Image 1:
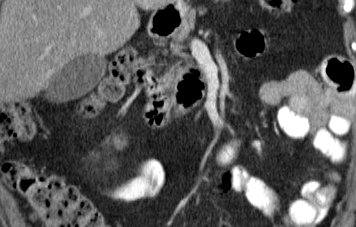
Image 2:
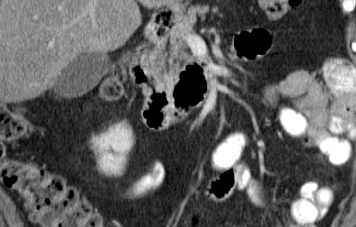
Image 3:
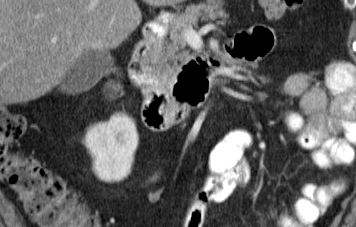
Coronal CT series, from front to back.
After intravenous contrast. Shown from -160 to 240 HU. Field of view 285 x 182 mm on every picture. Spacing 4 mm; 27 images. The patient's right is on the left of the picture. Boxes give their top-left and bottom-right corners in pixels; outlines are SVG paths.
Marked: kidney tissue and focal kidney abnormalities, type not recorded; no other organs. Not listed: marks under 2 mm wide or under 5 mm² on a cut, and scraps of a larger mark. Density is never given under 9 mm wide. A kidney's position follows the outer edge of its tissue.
Right kidney: first seen on image 2. On image 3, right kidney x1=83 y1=114 x2=140 y2=182. Images 1 to 3: no focal lesion recorded.
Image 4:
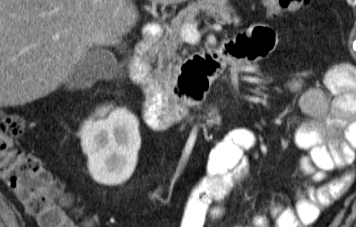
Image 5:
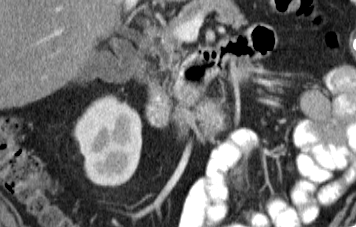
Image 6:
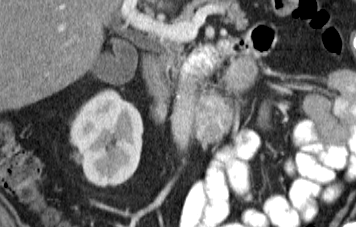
On image 5, right kidney x1=75 y1=96 x2=143 y2=189. Images 4 to 6: no focal lesion recorded.
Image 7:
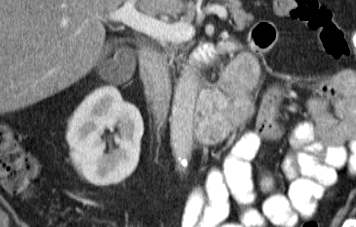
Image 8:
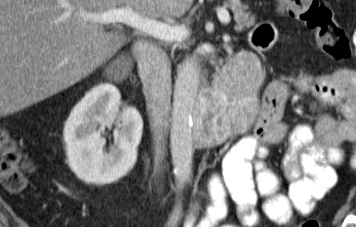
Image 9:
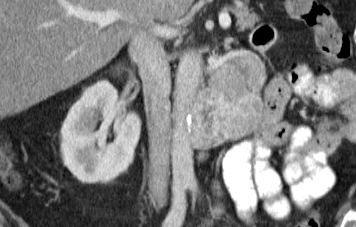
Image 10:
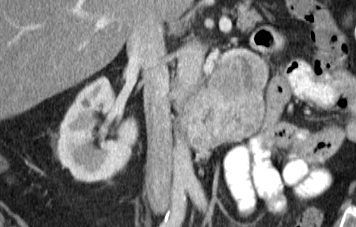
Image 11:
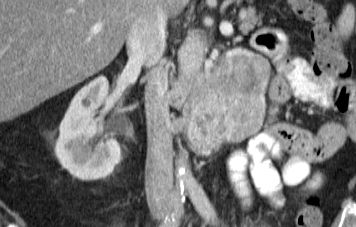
On image 10, right kidney x1=55 y1=75 x2=138 y2=183. 8 x 8 mm focal lesion of the right kidney, on images 10 to 11, widest on image 10 at x1=81 y1=97 x2=92 y2=109.
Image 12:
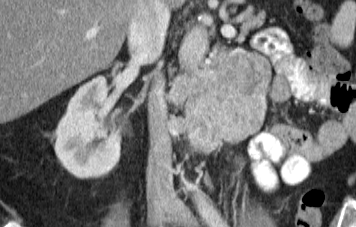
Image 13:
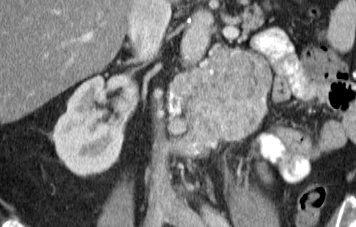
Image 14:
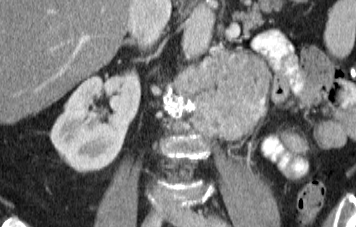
Image 12: right kidney x1=54 y1=73 x2=121 y2=180.
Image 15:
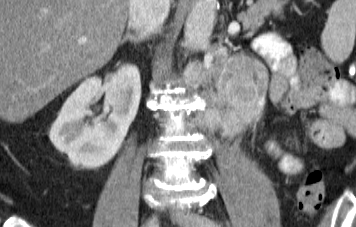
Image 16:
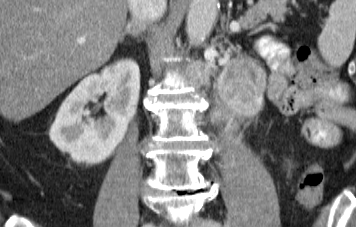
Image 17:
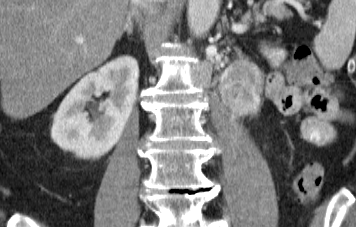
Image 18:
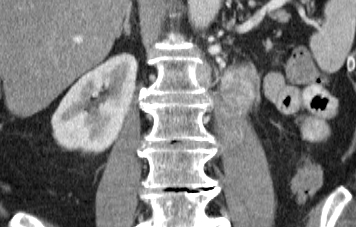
Image 15: right kidney x1=48 y1=64 x2=143 y2=169. No focal lesion is marked on images 15 to 18.
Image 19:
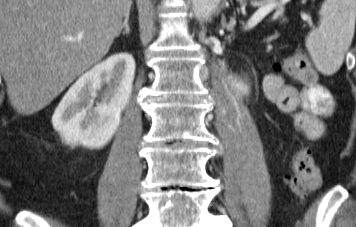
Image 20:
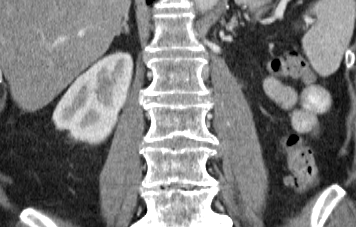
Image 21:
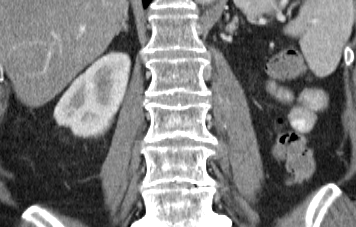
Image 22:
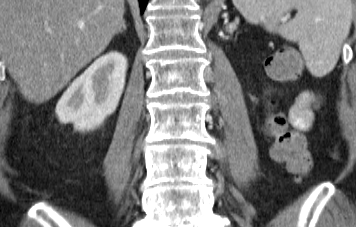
On image 21, right kidney x1=53 y1=49 x2=130 y2=137. Images 19 to 22: no focal lesion recorded.
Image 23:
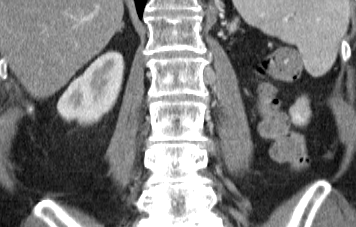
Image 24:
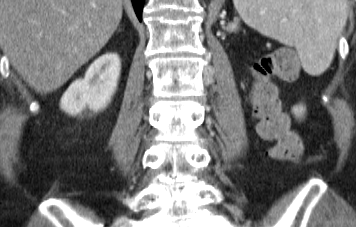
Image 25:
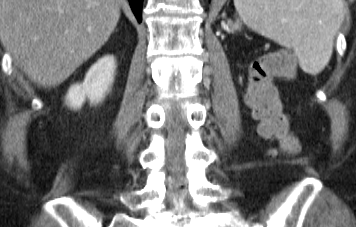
Image 24: right kidney x1=58 y1=51 x2=121 y2=116. Images 23 to 25: no focal lesion recorded.
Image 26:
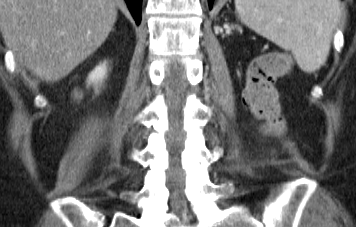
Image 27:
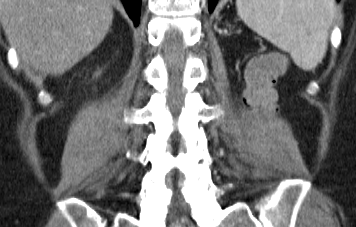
Image 26: right kidney x1=87 y1=65 x2=107 y2=86. Images 26 to 27: no focal lesion recorded. The right kidney ends on image 26.
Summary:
The right kidney has about 250 mL of tissue and one marked focal lesion.
There is no left kidney.